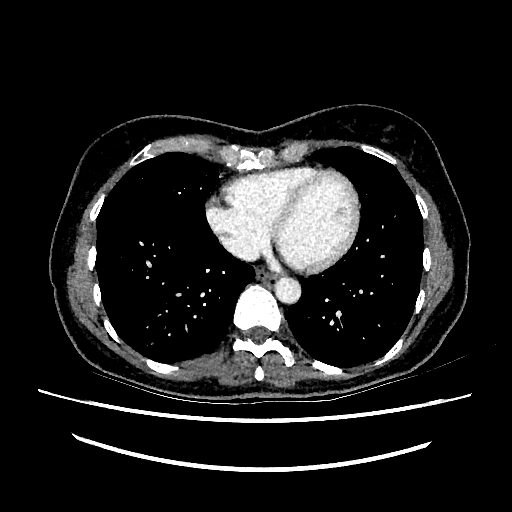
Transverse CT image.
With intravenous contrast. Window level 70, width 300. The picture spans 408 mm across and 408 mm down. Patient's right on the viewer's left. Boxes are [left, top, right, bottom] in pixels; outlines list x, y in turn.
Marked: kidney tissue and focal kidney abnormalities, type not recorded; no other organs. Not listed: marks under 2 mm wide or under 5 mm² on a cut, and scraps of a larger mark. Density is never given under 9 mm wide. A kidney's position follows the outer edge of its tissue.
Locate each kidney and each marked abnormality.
No kidney is on this slice, which lies about 7 cm above the level of the kidneys.